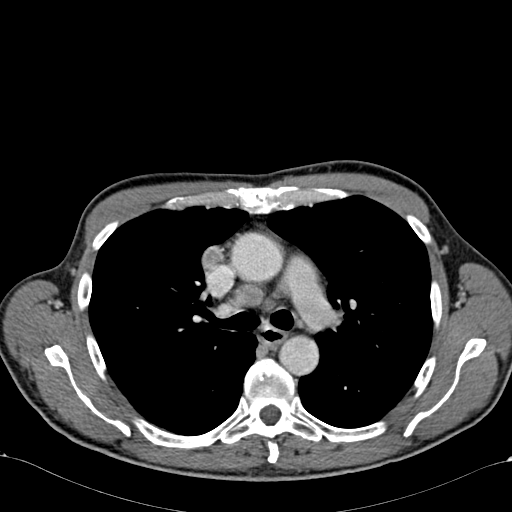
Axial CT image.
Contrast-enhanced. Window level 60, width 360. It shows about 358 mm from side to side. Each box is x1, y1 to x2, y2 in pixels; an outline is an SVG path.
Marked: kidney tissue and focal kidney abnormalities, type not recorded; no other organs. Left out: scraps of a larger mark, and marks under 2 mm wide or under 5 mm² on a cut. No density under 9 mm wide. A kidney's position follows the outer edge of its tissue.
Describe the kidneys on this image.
The slice lies above the level of the kidney, by roughly 18 cm; no kidney tissue is cut.